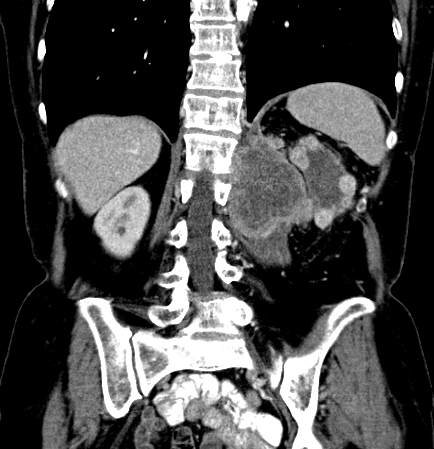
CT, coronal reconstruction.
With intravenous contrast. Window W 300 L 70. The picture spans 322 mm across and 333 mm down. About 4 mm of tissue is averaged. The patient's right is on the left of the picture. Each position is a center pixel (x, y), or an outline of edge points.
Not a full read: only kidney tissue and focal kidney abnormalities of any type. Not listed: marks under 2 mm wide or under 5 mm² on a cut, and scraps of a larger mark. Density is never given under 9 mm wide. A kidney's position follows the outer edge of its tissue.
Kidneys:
Right kidney tissue: outline (129, 186) (141, 186) (144, 188) (149, 197) (150, 212) (147, 223) (145, 225) (144, 231) (140, 239) (135, 243) (131, 253) (126, 257) (121, 257) (112, 253) (105, 247) (101, 238) (94, 229) (94, 222) (99, 210) (117, 194). The left kidney is not seen on this cut.
| Finding and side | Description | Size on this cut | Attenuation | Position |
|---|---|---|---|---|
| focal abnormality, right kidney | - | 6 x 5 mm | - | center (122, 231) |